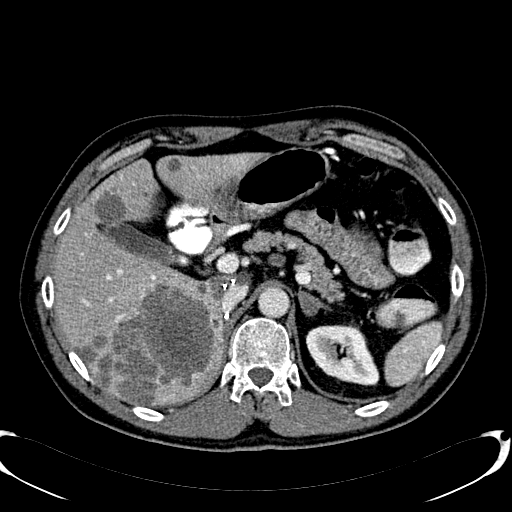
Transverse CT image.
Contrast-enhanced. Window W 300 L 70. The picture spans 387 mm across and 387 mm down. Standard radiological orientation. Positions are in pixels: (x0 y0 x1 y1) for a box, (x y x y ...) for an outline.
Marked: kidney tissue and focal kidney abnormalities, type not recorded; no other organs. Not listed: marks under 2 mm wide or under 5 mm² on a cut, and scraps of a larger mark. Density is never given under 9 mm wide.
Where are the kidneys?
The right kidney is absent. The left renal parenchyma is at (304 323 380 387), cut through its upper pole.
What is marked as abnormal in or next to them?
No focal abnormality is recorded in the left kidney on this cut.